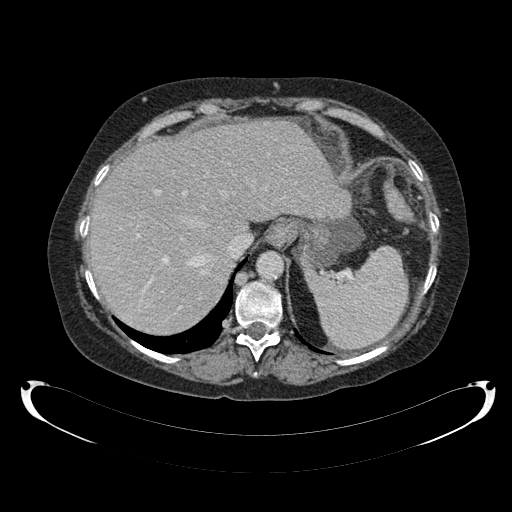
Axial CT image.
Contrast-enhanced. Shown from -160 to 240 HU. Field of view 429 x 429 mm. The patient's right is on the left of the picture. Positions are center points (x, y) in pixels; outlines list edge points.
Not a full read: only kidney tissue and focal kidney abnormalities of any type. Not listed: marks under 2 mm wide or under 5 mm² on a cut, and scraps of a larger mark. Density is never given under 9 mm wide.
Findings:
This slice is roughly 3 cm above the level of the kidney and shows no kidney.